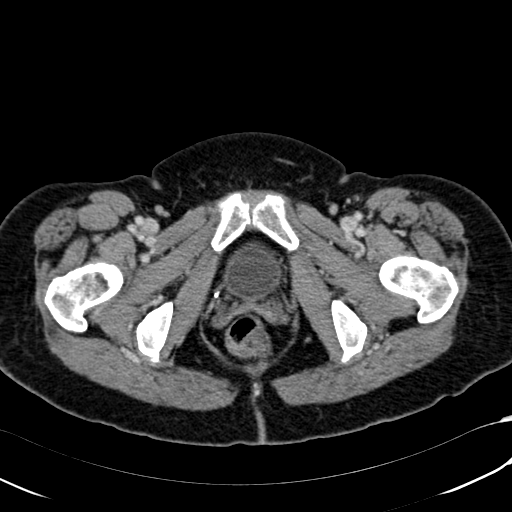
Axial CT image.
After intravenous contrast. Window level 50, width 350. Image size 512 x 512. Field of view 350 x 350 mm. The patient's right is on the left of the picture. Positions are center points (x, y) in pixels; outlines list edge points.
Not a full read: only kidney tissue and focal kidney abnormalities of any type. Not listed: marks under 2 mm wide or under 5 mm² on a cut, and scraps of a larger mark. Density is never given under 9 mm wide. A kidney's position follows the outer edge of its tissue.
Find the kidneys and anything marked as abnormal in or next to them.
No kidney is on this slice, which lies about 18 cm below the level of the kidneys.